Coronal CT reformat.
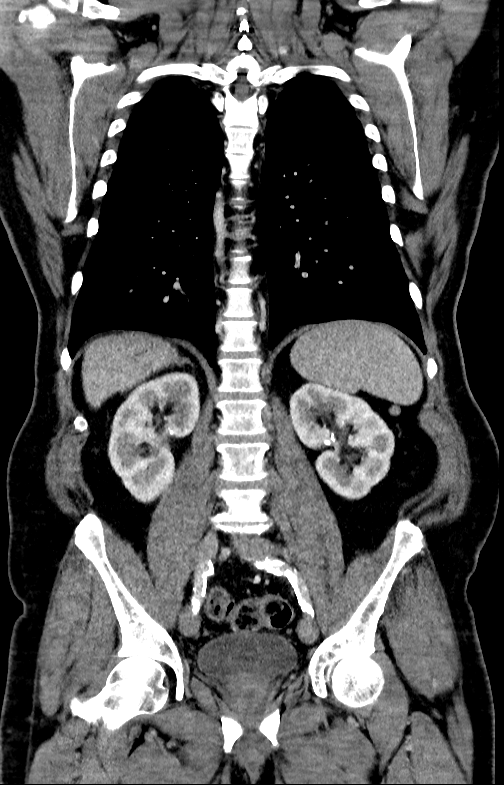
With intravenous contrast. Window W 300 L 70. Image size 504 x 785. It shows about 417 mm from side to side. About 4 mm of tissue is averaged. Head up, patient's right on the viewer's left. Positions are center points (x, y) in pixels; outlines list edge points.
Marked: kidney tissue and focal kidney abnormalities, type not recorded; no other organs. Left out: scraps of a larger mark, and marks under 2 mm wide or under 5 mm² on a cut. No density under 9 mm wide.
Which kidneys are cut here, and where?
Right kidney tissue: outline (174, 373) (186, 373) (194, 378) (199, 389) (200, 411) (197, 421) (183, 437) (170, 438) (168, 440) (171, 443) (170, 450) (174, 460) (173, 476) (166, 489) (155, 500) (151, 503) (143, 503) (133, 496) (118, 475) (113, 464) (111, 463) (108, 454) (108, 445) (110, 441) (110, 435) (112, 432) (112, 424) (119, 408) (135, 389) (147, 382). Left kidney tissue: outline (310, 383) (320, 384) (337, 392) (344, 392) (365, 400) (372, 409) (383, 419) (394, 434) (395, 449) (390, 461) (390, 468) (388, 474) (364, 498) (350, 500) (337, 494) (321, 478) (316, 469) (316, 462) (318, 457) (325, 451) (338, 451) (342, 458) (342, 463) (347, 466) (351, 473) (352, 472) (355, 466) (359, 465) (365, 459) (367, 455) (365, 452) (366, 450) (360, 447) (352, 446) (356, 437) (356, 431) (352, 423) (349, 421) (337, 422) (335, 413) (329, 409) (325, 408) (317, 413) (316, 420) (320, 425) (324, 426) (327, 430) (329, 435) (329, 439) (327, 441) (320, 447) (310, 448) (304, 444) (296, 432) (291, 418) (290, 401) (292, 396) (304, 384).
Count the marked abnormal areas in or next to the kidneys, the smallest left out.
None to list on this cut.
The right kidney shows no marked focal lesion here.